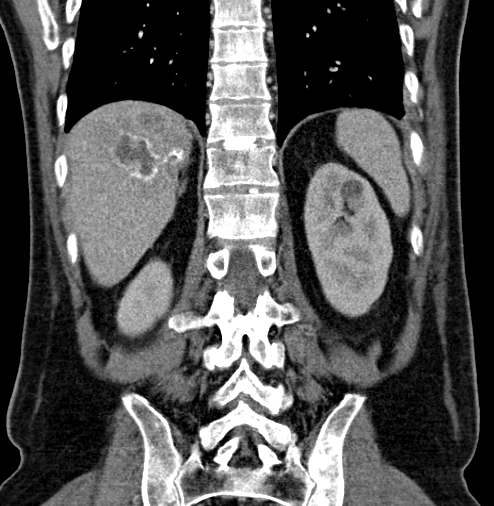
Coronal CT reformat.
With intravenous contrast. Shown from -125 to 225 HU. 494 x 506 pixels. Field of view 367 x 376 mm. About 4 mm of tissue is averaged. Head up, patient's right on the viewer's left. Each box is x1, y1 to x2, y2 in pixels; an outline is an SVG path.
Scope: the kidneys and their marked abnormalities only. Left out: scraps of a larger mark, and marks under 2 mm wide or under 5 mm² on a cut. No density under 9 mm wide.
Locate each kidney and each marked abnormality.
The right renal parenchyma is at x1=115 y1=256 x2=176 y2=336. Left kidney tissue: x1=302 y1=161 x2=396 y2=319.
| Finding | Site and notes | Size | Density | Location |
|---|---|---|---|---|
| abnormality, left kidney | lateral upper pole | 18 by 17 mm | about 5 HU inside, close to water in density, darker than the nearby kidney tissue (about 80 HU) | outline M347 180H357L362 184L363 192L360 199L346 201L342 198L340 193V188L341 185Z |
The right kidney shows no marked abnormality here.